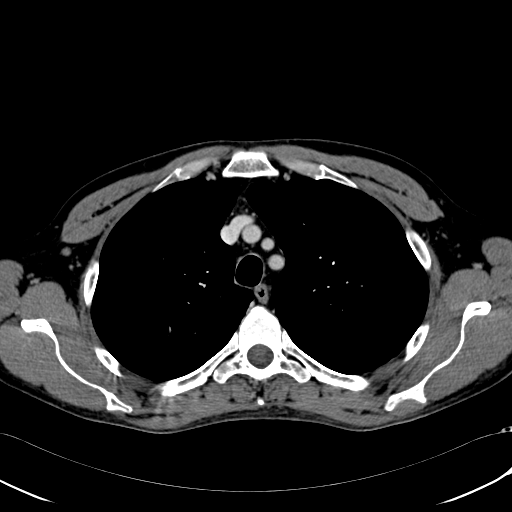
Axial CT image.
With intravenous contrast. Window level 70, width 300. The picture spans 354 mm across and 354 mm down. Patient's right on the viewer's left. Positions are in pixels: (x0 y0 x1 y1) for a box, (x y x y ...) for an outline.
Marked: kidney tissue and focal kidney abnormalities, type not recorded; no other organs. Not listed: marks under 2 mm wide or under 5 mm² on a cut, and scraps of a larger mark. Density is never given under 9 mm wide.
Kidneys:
The slice lies above the level of the kidneys, by roughly 23 cm; no kidney tissue is cut.